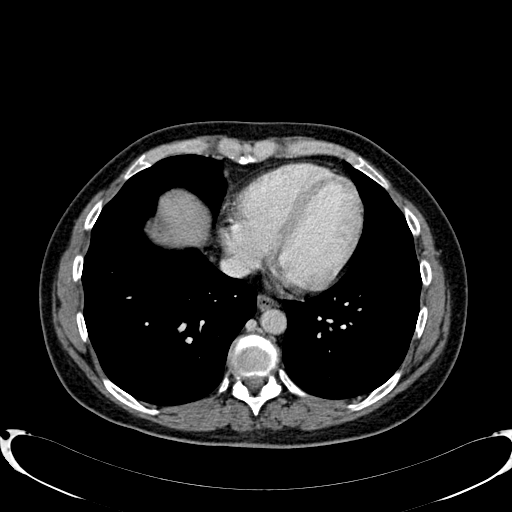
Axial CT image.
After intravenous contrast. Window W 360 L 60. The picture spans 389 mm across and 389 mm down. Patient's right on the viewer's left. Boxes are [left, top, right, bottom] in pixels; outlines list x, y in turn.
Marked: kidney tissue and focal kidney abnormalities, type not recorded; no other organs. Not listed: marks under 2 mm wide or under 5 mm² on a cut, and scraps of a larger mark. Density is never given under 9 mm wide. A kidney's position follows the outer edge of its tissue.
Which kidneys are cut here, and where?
This slice is roughly 7 cm above the level of the kidneys and shows no kidney.
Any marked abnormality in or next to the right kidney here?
No.
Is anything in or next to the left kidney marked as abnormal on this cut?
No.